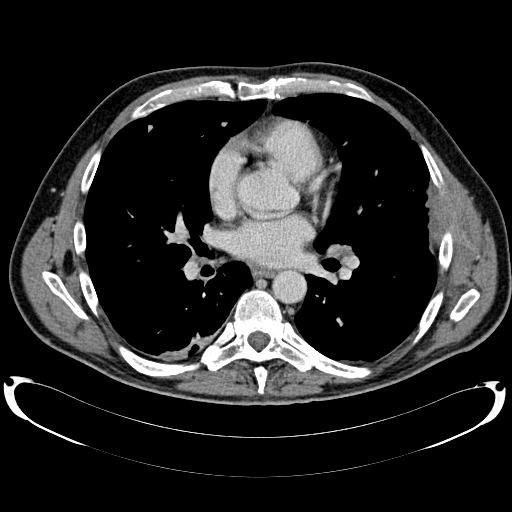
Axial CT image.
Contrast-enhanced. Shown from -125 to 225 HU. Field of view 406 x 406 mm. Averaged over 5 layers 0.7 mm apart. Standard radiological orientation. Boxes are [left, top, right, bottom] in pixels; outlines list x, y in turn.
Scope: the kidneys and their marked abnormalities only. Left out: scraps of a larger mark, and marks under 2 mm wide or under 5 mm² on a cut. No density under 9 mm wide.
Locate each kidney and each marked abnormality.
The slice lies above the level of the kidneys, by about 13 cm; no kidney tissue is cut.